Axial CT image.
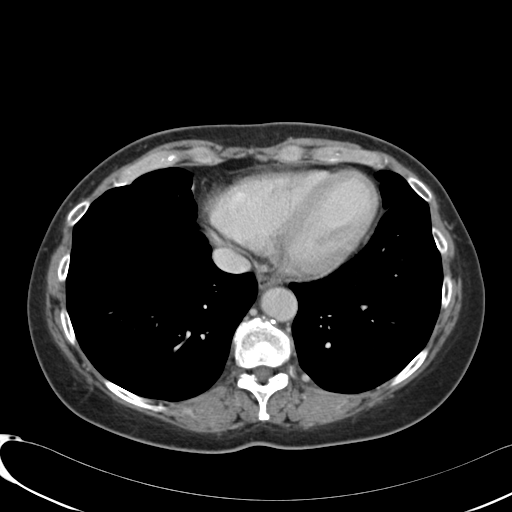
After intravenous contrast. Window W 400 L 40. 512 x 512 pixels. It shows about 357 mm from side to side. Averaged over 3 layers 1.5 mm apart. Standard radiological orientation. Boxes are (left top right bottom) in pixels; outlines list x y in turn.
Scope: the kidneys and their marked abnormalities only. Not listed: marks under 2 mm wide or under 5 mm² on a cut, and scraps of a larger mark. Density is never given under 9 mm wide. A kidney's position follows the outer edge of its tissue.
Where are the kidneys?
This slice is about 6 cm above the level of the kidneys and shows no kidney.
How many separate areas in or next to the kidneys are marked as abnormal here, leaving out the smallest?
None.